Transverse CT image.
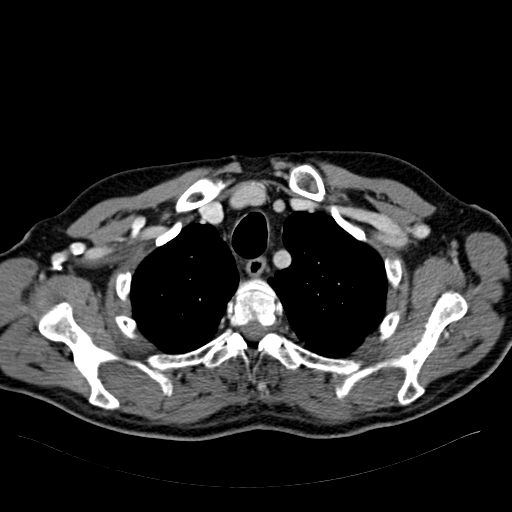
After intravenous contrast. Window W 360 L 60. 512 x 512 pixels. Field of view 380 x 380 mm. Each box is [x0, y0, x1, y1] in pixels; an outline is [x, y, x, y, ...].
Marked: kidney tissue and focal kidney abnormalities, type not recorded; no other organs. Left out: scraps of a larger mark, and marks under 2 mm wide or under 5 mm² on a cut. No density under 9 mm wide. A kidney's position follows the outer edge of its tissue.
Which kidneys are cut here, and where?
No kidney is on this slice, which lies about 23 cm above the level of the kidneys.
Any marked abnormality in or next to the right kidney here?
No.
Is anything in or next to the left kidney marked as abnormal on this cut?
No.